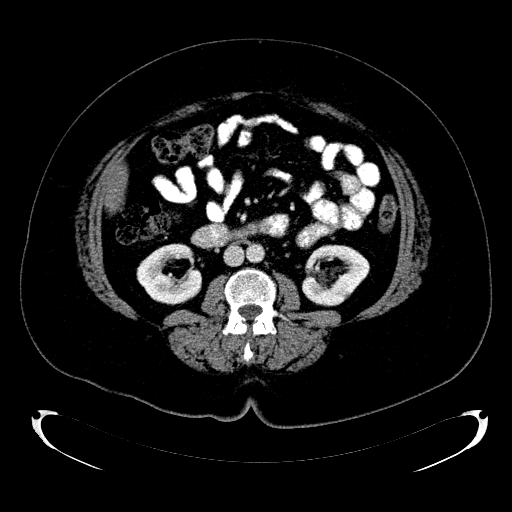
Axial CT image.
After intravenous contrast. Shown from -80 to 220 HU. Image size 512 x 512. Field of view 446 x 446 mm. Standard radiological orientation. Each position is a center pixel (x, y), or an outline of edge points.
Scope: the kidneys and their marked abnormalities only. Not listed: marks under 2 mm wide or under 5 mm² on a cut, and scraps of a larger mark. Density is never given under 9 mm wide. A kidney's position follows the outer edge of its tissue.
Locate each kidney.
Right kidney tissue: outline (170, 245) (186, 246) (191, 249) (192, 256) (176, 256) (170, 258) (163, 266) (162, 273) (165, 276) (170, 277) (172, 280) (177, 282) (182, 280) (186, 274) (191, 270) (199, 271) (201, 277) (201, 287) (199, 293) (190, 298) (189, 300) (178, 304) (166, 304) (154, 300) (147, 293) (146, 289) (140, 284) (138, 279) (138, 269) (141, 263) (157, 249). Left kidney tissue: outline (325, 246) (347, 246) (355, 249) (367, 259) (370, 265) (369, 273) (367, 274) (366, 278) (360, 283) (354, 292) (346, 300) (338, 305) (323, 305) (315, 303) (311, 301) (302, 290) (303, 281) (308, 277) (315, 279) (319, 284) (327, 288) (330, 288) (344, 273) (347, 272) (348, 266) (341, 259) (333, 257) (318, 259) (317, 260) (319, 261) (315, 265) (313, 270) (309, 272) (307, 270) (308, 259) (313, 251).
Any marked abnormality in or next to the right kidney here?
No. No lesion is recorded in the right kidney on this cut.
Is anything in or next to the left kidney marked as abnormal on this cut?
No. No focal abnormality is marked in the left kidney on this image.